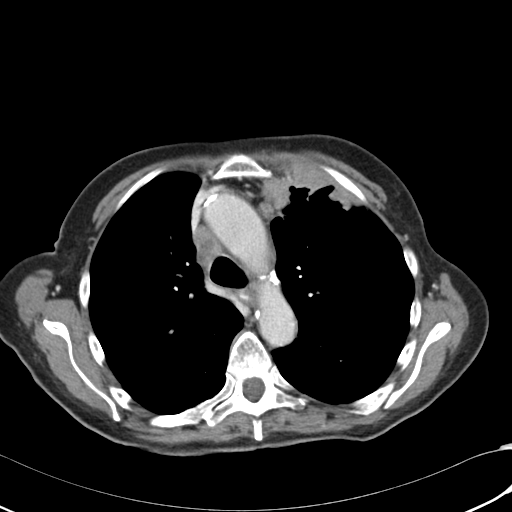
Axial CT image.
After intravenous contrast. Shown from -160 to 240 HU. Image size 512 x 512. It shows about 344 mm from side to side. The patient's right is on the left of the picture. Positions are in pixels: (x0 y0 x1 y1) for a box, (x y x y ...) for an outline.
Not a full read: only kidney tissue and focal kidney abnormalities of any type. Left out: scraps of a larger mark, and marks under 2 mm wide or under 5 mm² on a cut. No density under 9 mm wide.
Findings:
No kidney is on this slice, which lies roughly 16 cm above the level of the kidneys.